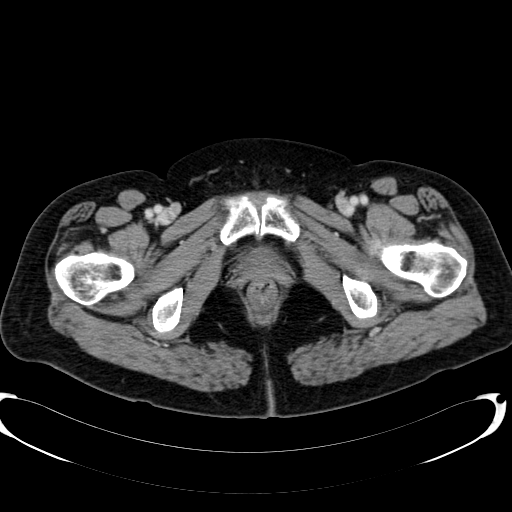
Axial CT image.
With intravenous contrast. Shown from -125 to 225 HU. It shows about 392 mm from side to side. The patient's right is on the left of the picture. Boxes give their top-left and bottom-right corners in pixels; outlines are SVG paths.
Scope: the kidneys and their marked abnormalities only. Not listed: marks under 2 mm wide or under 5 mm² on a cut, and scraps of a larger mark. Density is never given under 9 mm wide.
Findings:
The slice lies below the level of the kidneys, by roughly 19 cm; no kidney tissue is cut.